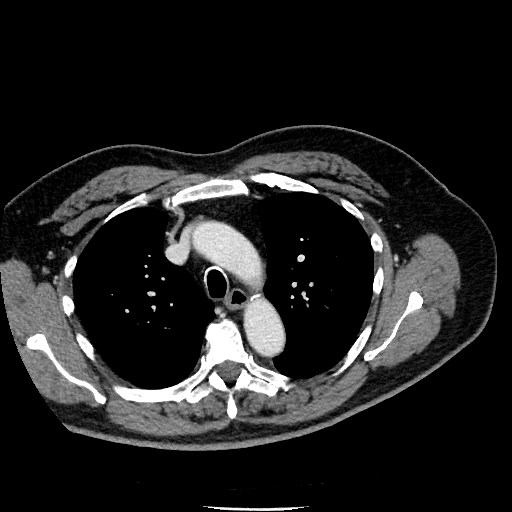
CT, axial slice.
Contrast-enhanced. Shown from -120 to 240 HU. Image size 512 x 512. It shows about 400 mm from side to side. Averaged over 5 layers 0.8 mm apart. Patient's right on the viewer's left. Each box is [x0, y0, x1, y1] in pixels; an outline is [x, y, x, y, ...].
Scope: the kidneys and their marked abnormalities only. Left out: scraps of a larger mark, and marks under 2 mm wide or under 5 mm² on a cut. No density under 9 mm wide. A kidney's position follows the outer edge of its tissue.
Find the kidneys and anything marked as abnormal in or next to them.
The slice lies above the level of the kidney, by about 16 cm; no kidney tissue is cut.